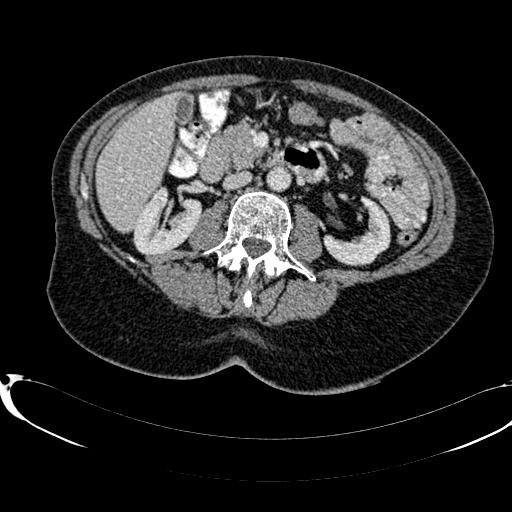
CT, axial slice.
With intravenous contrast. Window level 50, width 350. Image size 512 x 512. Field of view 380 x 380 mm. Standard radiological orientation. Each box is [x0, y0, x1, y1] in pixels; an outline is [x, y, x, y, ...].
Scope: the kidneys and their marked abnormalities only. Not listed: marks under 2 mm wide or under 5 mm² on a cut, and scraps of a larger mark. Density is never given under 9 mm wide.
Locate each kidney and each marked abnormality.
Right kidney tissue: outline [163, 186, 167, 187, 168, 193, 167, 205, 163, 208, 162, 213, 160, 214, 158, 223, 158, 227, 160, 229, 164, 228, 167, 230, 171, 227, 172, 220, 185, 208, 185, 207, 183, 206, 183, 201, 185, 201, 186, 199, 193, 199, 194, 201, 199, 202, 199, 204, 201, 205, 201, 216, 195, 223, 194, 228, 189, 236, 178, 247, 168, 252, 161, 252, 155, 255, 146, 255, 145, 253, 137, 251, 135, 242, 133, 241, 133, 236, 135, 235, 136, 220, 139, 216, 141, 209, 150, 200, 152, 195, 160, 187]. Left kidney tissue: outline [363, 197, 373, 200, 387, 214, 391, 234, 390, 242, 388, 248, 371, 263, 353, 265, 346, 264, 343, 261, 335, 259, 327, 251, 325, 241, 323, 239, 327, 234, 330, 234, 336, 240, 351, 241, 354, 238, 359, 237, 365, 233, 369, 227, 370, 213, 368, 208, 361, 203, 361, 198], cut through its middle third.
No abnormality is recorded in either kidney on this cut.